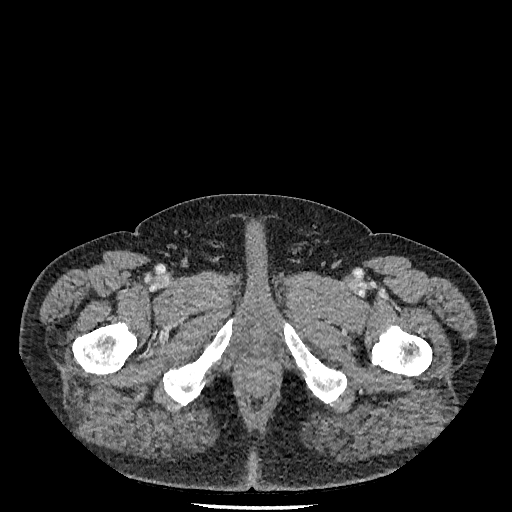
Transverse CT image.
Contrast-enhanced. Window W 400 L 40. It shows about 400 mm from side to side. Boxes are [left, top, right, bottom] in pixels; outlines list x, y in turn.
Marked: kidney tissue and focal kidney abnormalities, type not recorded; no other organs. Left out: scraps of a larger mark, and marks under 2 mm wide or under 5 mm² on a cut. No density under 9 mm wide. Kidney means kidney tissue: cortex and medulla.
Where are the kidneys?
This slice is roughly 21 cm below the level of the kidney and shows no kidney.
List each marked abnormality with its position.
None.